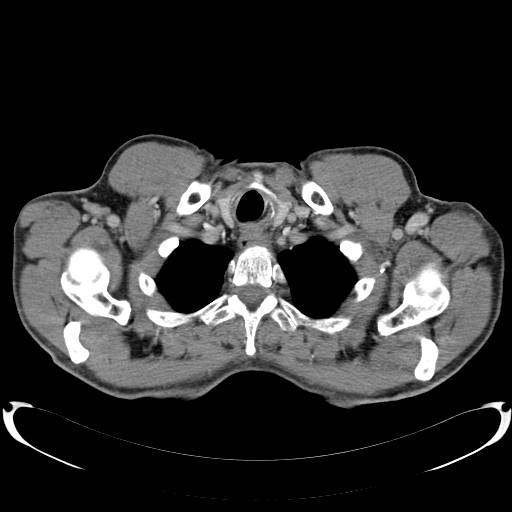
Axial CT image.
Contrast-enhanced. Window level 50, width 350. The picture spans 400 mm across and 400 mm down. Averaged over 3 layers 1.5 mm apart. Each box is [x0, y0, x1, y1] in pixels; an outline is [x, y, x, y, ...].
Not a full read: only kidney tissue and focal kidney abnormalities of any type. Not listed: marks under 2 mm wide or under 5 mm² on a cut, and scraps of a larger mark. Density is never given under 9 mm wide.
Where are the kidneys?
The slice lies above the level of the kidneys, by roughly 21 cm; no kidney tissue is cut.
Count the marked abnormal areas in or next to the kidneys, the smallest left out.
None.